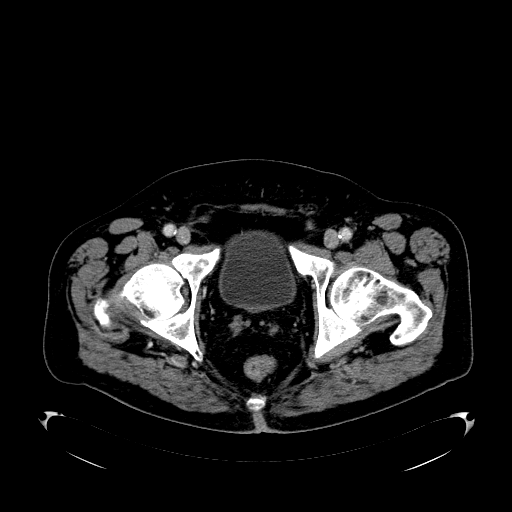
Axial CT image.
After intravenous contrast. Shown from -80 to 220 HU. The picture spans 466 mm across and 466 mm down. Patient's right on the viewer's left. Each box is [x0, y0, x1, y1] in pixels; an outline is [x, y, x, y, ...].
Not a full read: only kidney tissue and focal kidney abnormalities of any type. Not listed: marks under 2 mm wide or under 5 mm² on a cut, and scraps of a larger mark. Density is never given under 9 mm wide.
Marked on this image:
No kidney is on this slice, which lies about 21 cm below the level of the kidneys.